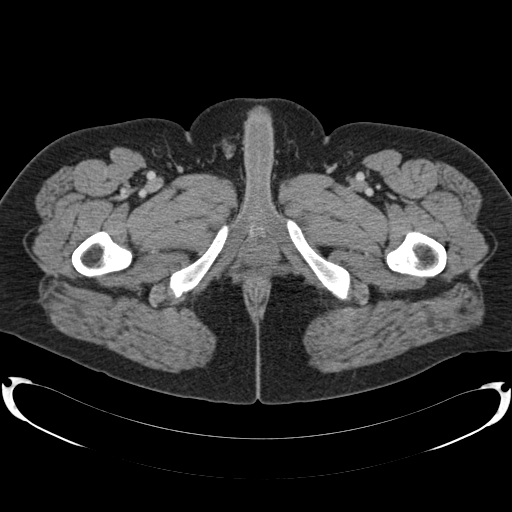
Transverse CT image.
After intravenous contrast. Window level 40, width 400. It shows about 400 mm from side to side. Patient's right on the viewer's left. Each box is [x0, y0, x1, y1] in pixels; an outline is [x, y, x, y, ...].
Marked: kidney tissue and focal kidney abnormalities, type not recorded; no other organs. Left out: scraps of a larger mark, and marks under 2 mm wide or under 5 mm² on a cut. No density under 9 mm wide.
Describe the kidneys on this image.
The slice lies below the level of the kidneys, by about 25 cm; no kidney tissue is cut.